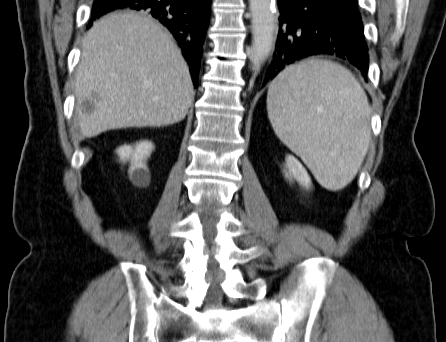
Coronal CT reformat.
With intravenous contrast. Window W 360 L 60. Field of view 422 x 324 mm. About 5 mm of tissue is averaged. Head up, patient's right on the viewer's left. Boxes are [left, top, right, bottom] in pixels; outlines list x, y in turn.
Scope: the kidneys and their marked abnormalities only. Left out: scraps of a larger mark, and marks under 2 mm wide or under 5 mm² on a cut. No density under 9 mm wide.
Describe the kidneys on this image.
Right kidney tissue: outline [140, 141, 148, 141, 151, 143, 153, 147, 152, 152, 146, 161, 148, 170, 144, 168, 140, 167, 129, 174, 127, 171, 127, 165, 129, 163, 127, 162, 126, 164, 122, 162, 117, 153, 117, 149, 120, 146, 124, 145, 132, 145, 133, 146]. Left kidney [283, 153, 313, 191].
[{"finding": "focal abnormality", "kidney": "right", "size": "21 x 20 mm", "density": "about 10 HU inside, hypodense to the adjacent parenchyma (90 HU)", "location": "[129, 166, 152, 190]"}]
No focal abnormality is marked in the left kidney on this image.